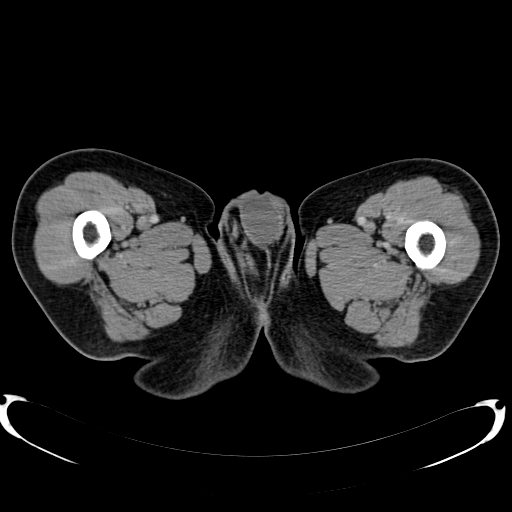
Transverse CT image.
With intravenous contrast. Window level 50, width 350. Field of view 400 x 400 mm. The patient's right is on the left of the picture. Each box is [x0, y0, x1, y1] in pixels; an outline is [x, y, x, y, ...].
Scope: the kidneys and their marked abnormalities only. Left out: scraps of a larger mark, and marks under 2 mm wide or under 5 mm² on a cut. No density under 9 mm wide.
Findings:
The slice lies below the level of the kidneys, by roughly 28 cm; no kidney tissue is cut.